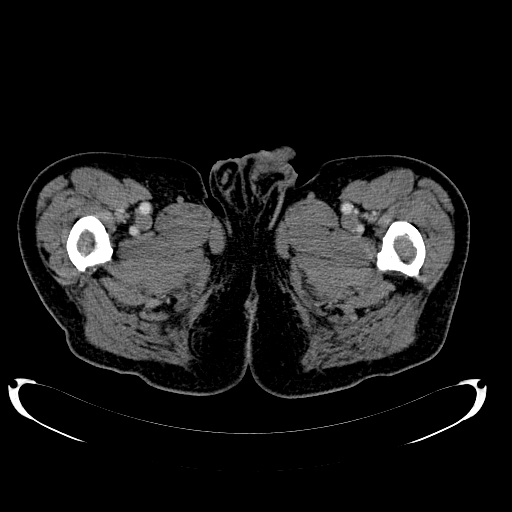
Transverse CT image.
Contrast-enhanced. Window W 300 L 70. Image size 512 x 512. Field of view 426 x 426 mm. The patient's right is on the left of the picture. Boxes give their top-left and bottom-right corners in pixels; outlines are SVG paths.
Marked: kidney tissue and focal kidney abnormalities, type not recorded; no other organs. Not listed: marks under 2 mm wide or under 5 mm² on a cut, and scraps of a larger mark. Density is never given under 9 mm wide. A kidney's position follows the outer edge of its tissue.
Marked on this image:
No kidney is on this slice, which lies roughly 25 cm below the level of the kidneys.